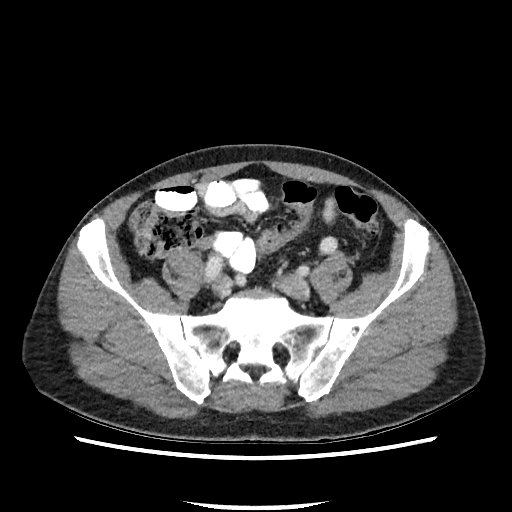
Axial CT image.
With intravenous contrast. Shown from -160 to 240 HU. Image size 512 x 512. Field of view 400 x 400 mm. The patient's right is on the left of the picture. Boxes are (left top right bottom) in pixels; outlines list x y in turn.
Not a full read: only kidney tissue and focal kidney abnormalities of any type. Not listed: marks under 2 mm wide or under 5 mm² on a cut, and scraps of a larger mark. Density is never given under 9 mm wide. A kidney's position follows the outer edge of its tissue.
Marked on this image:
This slice is about 10 cm below the level of the kidneys and shows no kidney.